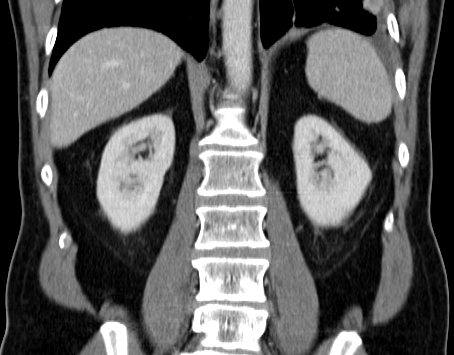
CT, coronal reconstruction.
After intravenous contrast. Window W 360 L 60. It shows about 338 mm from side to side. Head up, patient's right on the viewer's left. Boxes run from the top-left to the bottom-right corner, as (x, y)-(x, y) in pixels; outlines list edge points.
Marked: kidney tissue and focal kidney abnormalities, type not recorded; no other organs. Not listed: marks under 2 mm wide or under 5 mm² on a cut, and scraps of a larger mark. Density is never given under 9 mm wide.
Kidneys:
Right kidney (94, 111)-(177, 234). The left renal parenchyma is at (291, 113)-(373, 229).
No focal abnormality is marked in either kidney on this image.